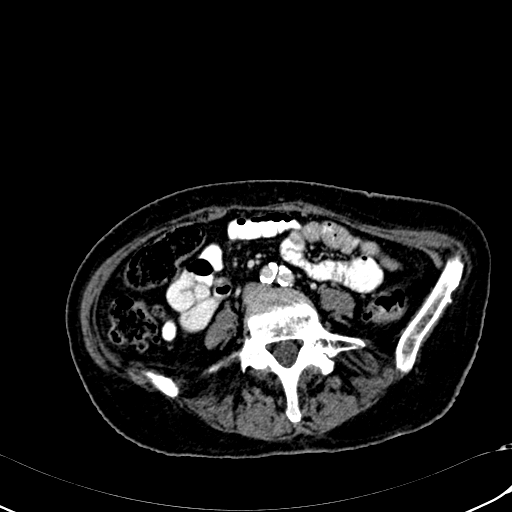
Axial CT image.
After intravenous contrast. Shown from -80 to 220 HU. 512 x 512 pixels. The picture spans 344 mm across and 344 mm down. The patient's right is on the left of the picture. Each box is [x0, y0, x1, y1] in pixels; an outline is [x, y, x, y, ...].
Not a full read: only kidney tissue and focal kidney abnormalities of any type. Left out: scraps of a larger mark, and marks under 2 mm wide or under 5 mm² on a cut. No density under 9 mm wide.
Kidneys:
The slice lies below the level of the kidneys, by less than 3 cm; no kidney tissue is cut.